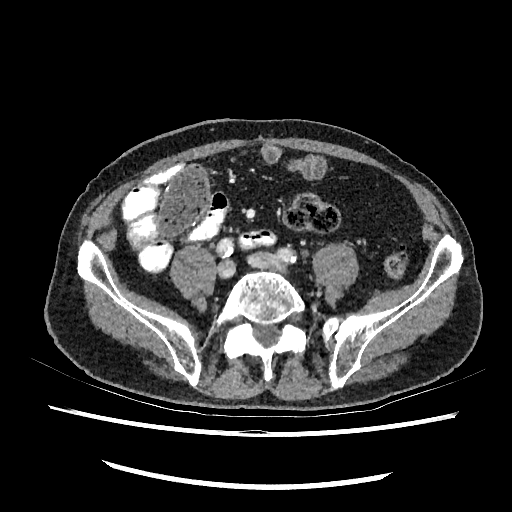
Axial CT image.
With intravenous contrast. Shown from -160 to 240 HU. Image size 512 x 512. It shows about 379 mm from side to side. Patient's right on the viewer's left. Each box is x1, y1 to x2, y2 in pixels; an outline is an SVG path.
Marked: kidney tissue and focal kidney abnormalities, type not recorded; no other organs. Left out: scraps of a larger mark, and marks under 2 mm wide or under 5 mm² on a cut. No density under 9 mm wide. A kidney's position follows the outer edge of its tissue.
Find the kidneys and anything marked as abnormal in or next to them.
This slice is about 6 cm below the level of the kidneys and shows no kidney.